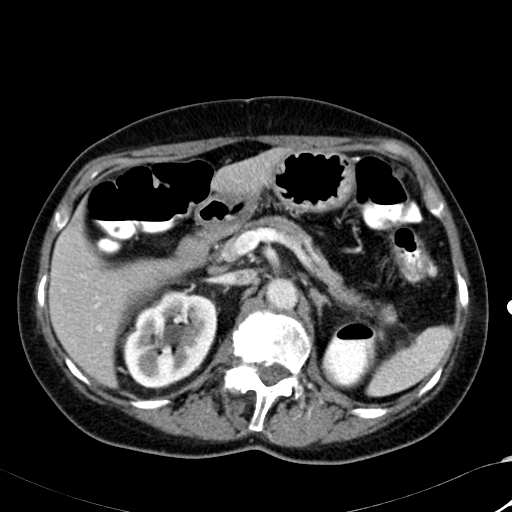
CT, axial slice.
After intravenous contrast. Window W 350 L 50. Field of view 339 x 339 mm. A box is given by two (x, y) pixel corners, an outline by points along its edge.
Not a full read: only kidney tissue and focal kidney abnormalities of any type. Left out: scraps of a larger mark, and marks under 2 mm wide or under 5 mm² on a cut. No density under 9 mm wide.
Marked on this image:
Right kidney tissue: outline (171, 293) (184, 293) (188, 296) (200, 296) (208, 299) (215, 305) (216, 331) (214, 334) (214, 340) (203, 361) (192, 373) (180, 380) (177, 380) (163, 387) (145, 387) (144, 385) (139, 384) (131, 376) (124, 362) (124, 341) (137, 324) (136, 318) (139, 314) (139, 310) (147, 305) (155, 303) (161, 297). There is no left kidney.
The right kidney shows no marked lesion here.